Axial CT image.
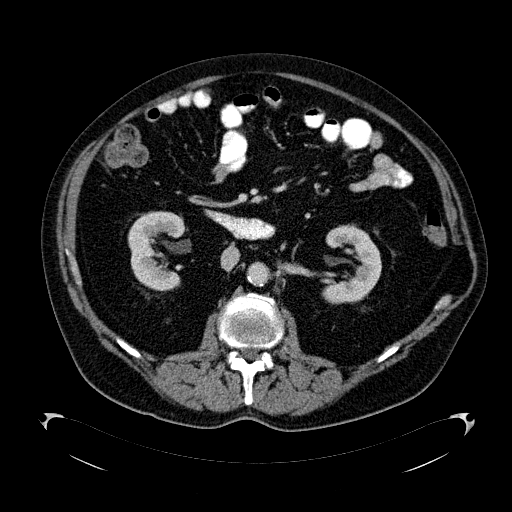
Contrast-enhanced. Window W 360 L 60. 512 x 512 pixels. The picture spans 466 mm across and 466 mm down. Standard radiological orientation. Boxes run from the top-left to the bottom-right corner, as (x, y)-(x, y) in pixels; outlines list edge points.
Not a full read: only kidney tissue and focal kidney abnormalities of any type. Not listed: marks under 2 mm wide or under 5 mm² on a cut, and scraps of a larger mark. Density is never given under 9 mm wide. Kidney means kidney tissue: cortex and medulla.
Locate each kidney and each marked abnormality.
Right kidney tissue: outline (150, 212) (169, 212) (176, 214) (183, 219) (185, 225) (185, 231) (179, 238) (172, 238) (166, 231) (163, 231) (160, 233) (160, 230) (159, 235) (149, 243) (152, 245) (154, 251) (153, 259) (156, 261) (157, 264) (167, 272) (176, 272) (179, 276) (179, 285) (174, 289) (167, 291) (155, 291) (150, 287) (144, 285) (136, 277) (132, 265) (131, 267) (132, 250) (129, 246) (130, 229) (141, 216). Left kidney tissue: outline (344, 226) (356, 227) (363, 230) (370, 236) (380, 252) (380, 258) (382, 260) (382, 270) (377, 284) (364, 299) (351, 303) (331, 303) (328, 302) (324, 297) (324, 291) (330, 288) (331, 285) (339, 285) (346, 283) (355, 275) (360, 267) (359, 256) (353, 246) (344, 244) (340, 247) (330, 248) (326, 243) (327, 235) (331, 231) (336, 228).
No lesion is recorded in the right kidney on this cut.